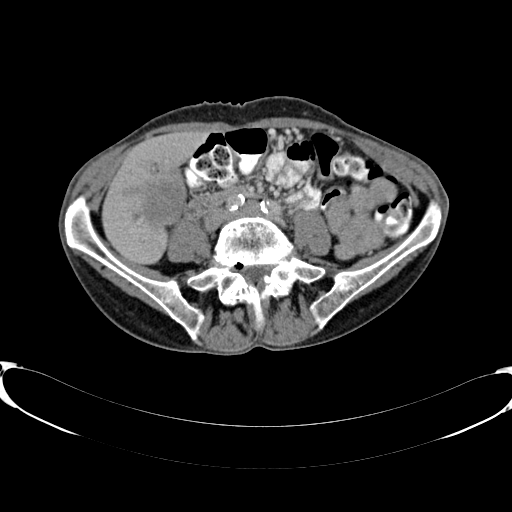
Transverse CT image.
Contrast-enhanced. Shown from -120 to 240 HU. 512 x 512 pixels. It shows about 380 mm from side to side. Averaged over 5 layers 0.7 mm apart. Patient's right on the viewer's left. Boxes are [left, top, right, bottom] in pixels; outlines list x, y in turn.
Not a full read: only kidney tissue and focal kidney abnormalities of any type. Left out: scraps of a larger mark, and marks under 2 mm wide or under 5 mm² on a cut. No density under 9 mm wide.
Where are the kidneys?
This slice is less than 3 cm below the level of the kidneys and shows no kidney.
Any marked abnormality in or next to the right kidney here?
No.
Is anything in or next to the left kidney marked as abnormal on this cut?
No.